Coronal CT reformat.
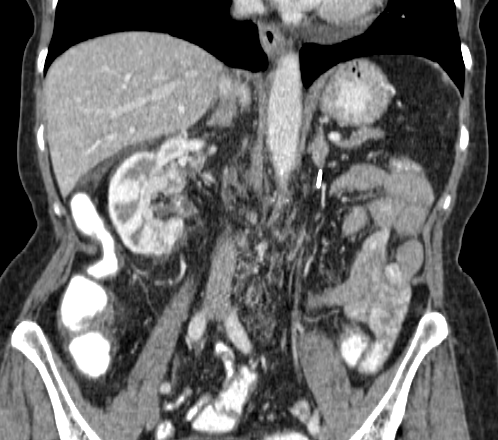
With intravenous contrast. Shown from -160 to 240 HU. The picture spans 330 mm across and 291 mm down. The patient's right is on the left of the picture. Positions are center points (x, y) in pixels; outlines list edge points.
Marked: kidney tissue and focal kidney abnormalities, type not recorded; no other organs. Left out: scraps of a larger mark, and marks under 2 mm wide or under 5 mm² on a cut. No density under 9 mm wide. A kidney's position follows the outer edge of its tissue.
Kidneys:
Right kidney tissue: outline (170, 138) (199, 138) (200, 141) (203, 143) (203, 147) (196, 150) (187, 150) (183, 156) (177, 156) (173, 161) (171, 161) (163, 167) (166, 170) (184, 170) (185, 186) (181, 193) (173, 197) (165, 197) (163, 193) (159, 193) (155, 199) (149, 201) (149, 208) (145, 216) (149, 218) (150, 222) (182, 220) (183, 229) (177, 242) (172, 248) (170, 258) (151, 258) (149, 256) (142, 256) (130, 249) (127, 249) (123, 239) (118, 233) (111, 220) (111, 216) (109, 213) (109, 190) (119, 166) (126, 159) (139, 152) (146, 152) (148, 150) (153, 152) (160, 146) (161, 143). The left kidney is not seen on this cut.
No focal abnormality is marked in the right kidney on this image.